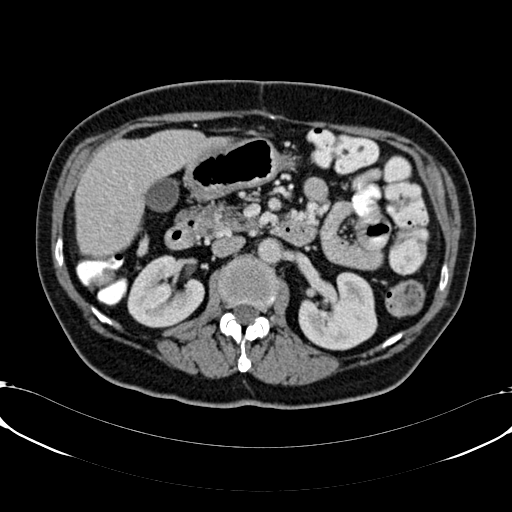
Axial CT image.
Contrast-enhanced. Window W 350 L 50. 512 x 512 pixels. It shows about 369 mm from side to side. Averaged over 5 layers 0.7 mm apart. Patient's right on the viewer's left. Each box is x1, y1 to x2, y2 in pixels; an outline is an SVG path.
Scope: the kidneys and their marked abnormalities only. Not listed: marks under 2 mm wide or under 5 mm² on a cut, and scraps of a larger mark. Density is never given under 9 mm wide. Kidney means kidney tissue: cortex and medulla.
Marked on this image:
The right renal parenchyma is at x1=126 y1=254 x2=207 y2=330, at the level of its middle third. The left renal parenchyma is at x1=296 y1=270 x2=380 y2=353, at the level of its middle third.
No focal abnormality is marked in either kidney on this image.